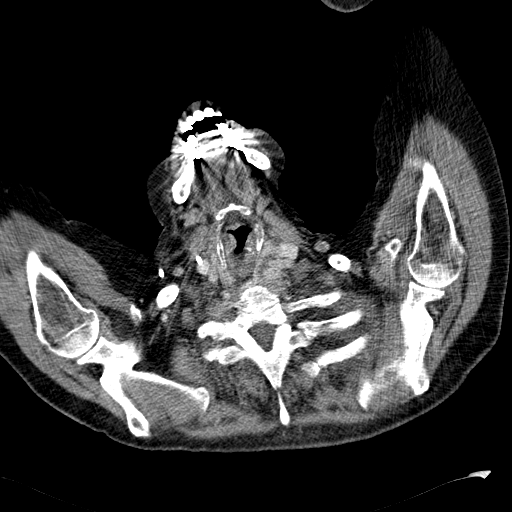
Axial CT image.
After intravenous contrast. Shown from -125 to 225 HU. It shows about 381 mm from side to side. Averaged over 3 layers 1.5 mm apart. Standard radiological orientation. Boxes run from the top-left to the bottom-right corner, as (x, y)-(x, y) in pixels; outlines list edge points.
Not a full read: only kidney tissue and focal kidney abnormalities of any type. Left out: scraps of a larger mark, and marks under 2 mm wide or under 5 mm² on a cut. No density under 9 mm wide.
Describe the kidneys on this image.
The slice lies above the level of the kidneys, by about 21 cm; no kidney tissue is cut.